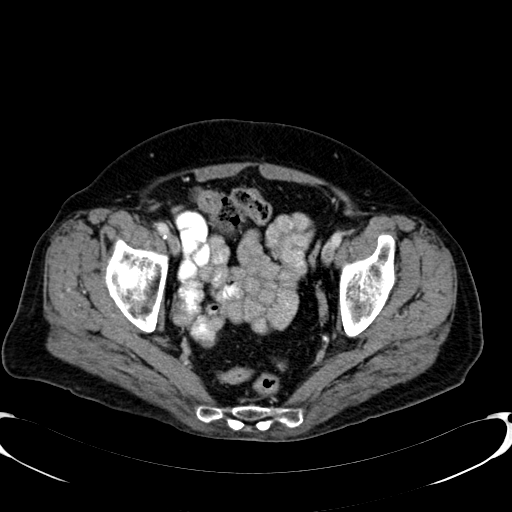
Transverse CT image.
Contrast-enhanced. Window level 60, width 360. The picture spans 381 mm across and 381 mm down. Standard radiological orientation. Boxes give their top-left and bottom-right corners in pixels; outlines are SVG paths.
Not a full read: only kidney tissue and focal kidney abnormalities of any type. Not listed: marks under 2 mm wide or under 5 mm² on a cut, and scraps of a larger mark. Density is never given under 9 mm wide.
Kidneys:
The slice lies below the level of the kidney, by roughly 10 cm; no kidney tissue is cut.